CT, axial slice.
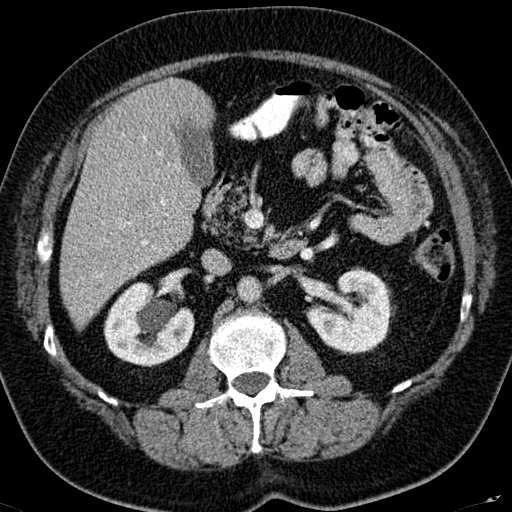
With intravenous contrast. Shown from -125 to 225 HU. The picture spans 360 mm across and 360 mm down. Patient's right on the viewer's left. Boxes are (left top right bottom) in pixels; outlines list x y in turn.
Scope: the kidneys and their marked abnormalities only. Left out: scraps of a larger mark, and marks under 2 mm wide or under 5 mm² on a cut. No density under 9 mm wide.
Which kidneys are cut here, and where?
The right renal parenchyma is at (103 281 197 368); the slice crosses its mid portion. The left renal parenchyma is at (307 267 393 355), cut through its mid portion.
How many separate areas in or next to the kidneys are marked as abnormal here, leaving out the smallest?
None to list on this cut.
No lesion is recorded in the left kidney on this cut.